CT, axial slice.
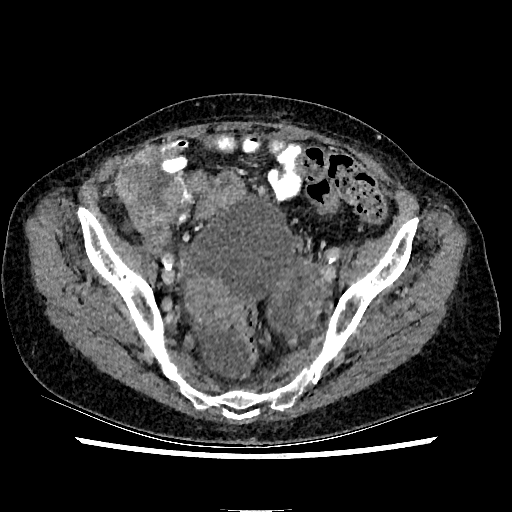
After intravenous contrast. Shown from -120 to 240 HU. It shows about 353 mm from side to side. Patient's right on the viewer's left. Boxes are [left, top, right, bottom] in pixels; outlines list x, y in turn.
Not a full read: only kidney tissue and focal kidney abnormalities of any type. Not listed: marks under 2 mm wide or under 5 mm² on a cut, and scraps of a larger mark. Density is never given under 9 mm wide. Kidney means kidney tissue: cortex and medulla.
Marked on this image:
The slice lies below the level of the kidneys, by about 10 cm; no kidney tissue is cut.